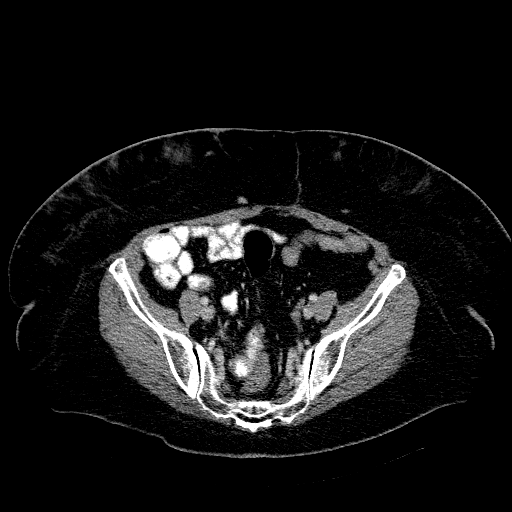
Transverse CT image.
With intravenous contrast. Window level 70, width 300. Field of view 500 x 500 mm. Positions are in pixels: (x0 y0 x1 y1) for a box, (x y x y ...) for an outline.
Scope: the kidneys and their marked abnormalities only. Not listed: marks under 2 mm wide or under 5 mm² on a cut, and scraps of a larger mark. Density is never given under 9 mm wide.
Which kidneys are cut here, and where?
This slice is roughly 12 cm below the level of the kidneys and shows no kidney.
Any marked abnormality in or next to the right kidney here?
No.
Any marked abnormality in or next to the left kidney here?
No.